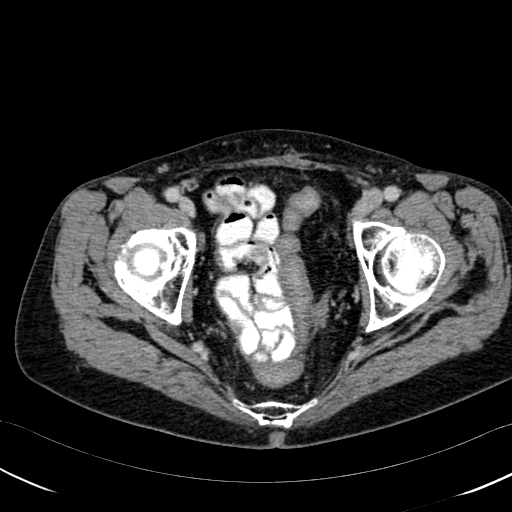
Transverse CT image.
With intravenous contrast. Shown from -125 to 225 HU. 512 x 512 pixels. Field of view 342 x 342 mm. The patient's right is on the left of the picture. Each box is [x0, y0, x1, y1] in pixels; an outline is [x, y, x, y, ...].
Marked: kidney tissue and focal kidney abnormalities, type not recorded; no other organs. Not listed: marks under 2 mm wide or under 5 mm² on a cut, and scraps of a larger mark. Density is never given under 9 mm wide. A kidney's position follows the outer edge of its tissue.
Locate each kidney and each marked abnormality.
This slice is roughly 12 cm below the level of the kidneys and shows no kidney.